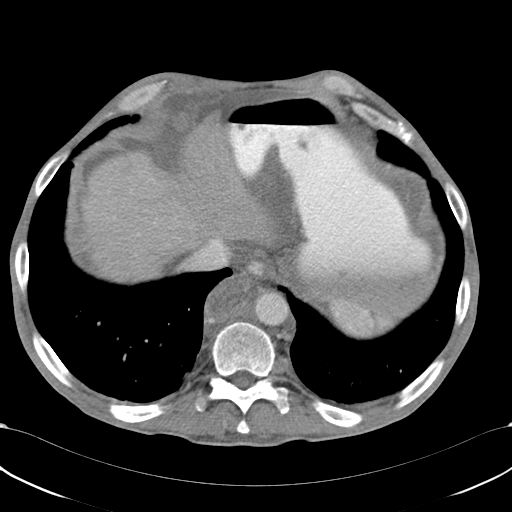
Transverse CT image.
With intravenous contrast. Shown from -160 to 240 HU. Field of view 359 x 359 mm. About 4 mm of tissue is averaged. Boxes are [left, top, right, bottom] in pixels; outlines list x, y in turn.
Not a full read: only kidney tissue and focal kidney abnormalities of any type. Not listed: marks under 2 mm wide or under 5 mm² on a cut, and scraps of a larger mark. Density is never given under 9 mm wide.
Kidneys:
This slice is about 8 cm above the level of the kidney and shows no kidney.